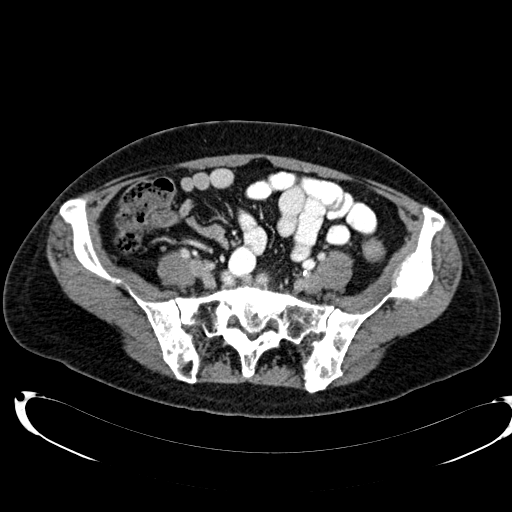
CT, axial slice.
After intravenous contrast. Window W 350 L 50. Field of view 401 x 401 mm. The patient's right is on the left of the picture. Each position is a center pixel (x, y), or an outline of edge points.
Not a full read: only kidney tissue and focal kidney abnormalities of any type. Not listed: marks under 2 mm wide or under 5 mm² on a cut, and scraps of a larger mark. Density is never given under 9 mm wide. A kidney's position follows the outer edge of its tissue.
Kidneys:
The slice lies below the level of the kidneys, by roughly 4 cm; no kidney tissue is cut.